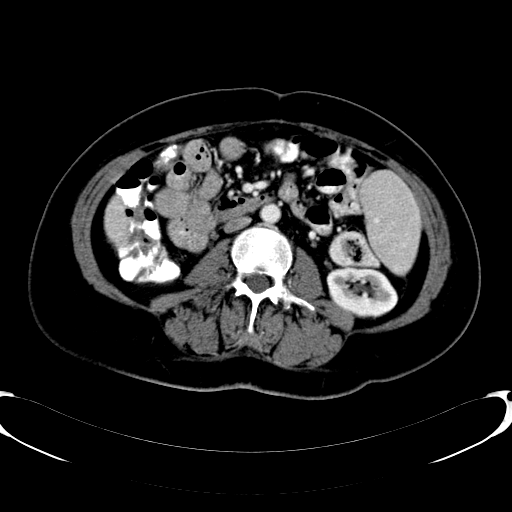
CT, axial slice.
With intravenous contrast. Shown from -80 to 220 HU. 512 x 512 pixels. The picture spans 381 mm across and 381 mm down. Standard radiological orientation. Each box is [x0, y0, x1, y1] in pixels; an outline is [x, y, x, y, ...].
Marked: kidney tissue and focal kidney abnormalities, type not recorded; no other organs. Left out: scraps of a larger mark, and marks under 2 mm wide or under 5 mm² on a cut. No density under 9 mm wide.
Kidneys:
No right kidney on this image. Left kidney [325, 266, 400, 319].
No lesion is recorded in the left kidney on this cut.